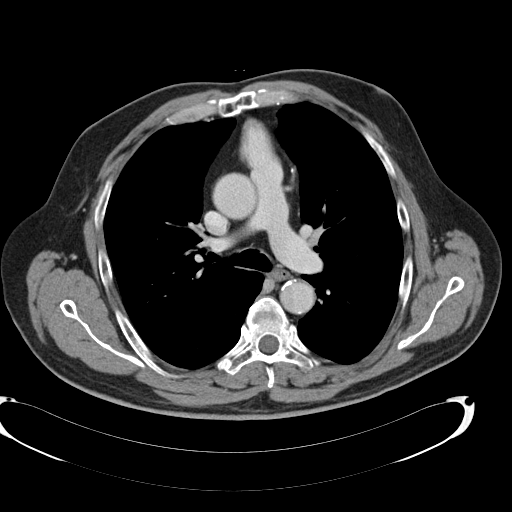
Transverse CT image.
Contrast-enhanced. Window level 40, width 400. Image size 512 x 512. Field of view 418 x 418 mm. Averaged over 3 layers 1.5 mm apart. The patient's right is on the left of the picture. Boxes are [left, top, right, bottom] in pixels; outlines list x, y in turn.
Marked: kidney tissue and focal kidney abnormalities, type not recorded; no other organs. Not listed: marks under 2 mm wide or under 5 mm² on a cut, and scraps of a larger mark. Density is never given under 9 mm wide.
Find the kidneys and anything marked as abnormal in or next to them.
This slice is about 17 cm above the level of the kidneys and shows no kidney.